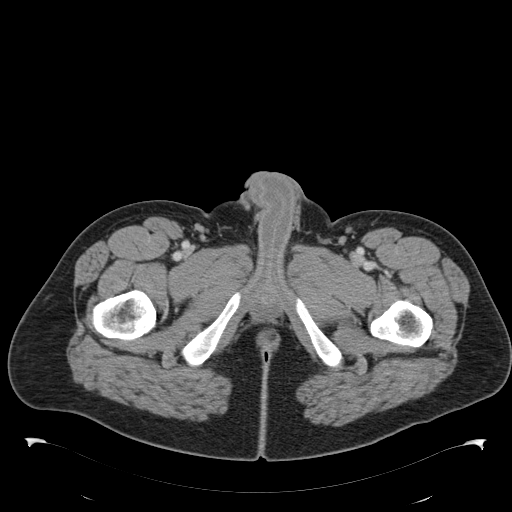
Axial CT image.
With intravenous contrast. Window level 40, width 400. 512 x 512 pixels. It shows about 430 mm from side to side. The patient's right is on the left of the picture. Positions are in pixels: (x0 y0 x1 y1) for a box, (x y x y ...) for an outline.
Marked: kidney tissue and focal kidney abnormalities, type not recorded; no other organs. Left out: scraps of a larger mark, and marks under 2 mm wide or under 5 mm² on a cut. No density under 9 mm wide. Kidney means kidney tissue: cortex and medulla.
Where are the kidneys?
This slice is roughly 27 cm below the level of the kidneys and shows no kidney.
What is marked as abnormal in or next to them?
None.